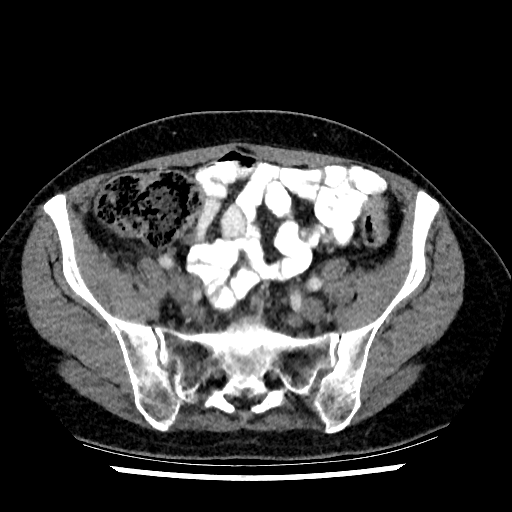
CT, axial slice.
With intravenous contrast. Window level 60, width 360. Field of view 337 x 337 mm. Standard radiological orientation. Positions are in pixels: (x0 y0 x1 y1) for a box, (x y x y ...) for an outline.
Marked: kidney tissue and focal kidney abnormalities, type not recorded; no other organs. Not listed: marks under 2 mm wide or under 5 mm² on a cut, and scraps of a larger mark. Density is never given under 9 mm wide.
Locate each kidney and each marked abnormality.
This slice is about 9 cm below the level of the kidneys and shows no kidney.